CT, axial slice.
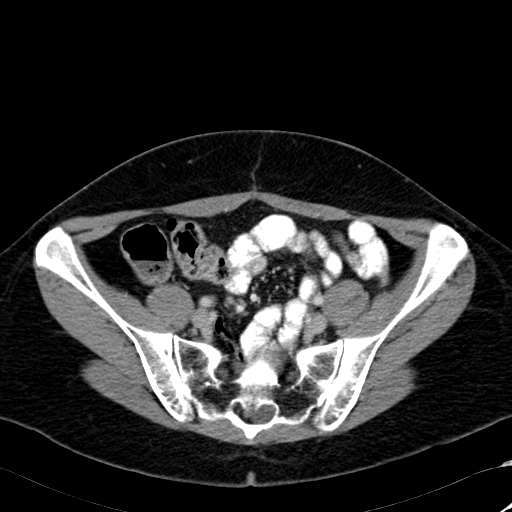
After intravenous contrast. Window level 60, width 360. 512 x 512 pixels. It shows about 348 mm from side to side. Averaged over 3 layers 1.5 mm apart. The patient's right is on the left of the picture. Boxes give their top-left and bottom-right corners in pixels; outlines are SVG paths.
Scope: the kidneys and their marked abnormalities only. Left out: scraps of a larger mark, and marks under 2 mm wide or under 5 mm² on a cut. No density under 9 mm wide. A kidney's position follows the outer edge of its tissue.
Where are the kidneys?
The slice lies below the level of the kidneys, by about 4 cm; no kidney tissue is cut.
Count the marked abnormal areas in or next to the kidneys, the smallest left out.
None.